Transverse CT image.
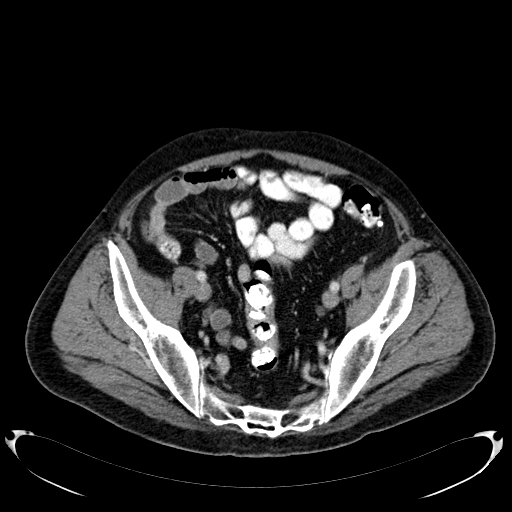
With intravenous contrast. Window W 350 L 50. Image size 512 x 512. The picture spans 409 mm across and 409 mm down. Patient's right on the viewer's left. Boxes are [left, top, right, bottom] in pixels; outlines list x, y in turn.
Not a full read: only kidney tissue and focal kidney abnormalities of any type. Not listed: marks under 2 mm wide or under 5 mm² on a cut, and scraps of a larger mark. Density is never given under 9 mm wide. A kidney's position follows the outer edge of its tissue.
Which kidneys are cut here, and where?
This slice is about 12 cm below the level of the kidneys and shows no kidney.
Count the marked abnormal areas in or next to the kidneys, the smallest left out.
None.